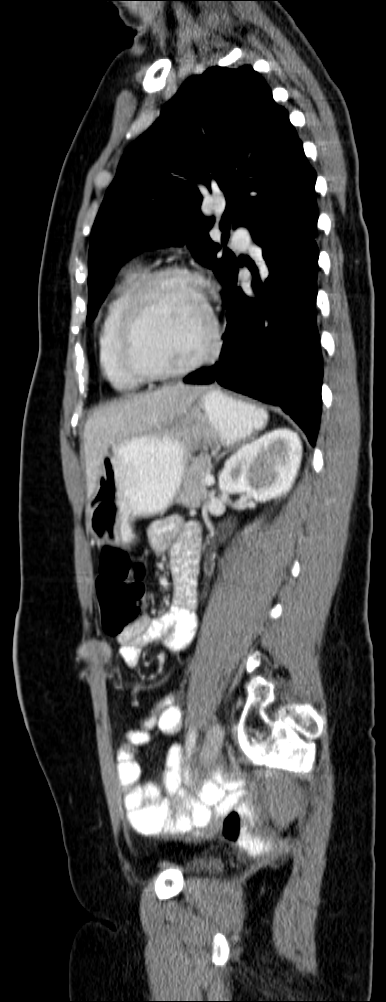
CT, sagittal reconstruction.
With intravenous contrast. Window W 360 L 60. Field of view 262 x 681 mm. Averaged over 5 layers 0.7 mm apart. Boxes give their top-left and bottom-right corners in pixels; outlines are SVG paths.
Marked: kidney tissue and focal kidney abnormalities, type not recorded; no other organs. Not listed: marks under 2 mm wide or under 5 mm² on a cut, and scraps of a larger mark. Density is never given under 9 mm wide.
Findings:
Left kidney tissue: outline M277 428H291L299 436L302 444L300 451L301 462L299 465V472L296 477L295 484L290 489L287 495L276 499H270L267 501H258L241 494H230L221 491L219 479L225 462L246 444L251 441H256L262 435Z.
No focal abnormality is marked in the left kidney on this image.